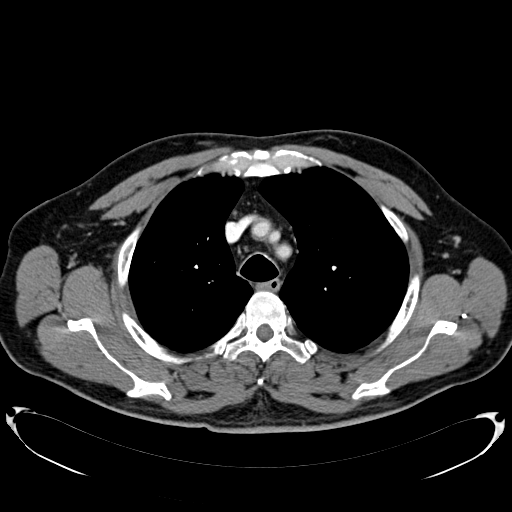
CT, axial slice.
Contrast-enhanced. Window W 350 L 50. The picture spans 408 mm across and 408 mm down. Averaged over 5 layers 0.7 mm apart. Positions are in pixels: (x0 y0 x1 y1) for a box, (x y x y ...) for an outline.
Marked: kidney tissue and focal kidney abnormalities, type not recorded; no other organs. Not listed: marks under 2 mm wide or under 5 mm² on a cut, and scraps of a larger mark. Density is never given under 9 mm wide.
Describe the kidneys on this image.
The slice lies above the level of the kidneys, by roughly 24 cm; no kidney tissue is cut.